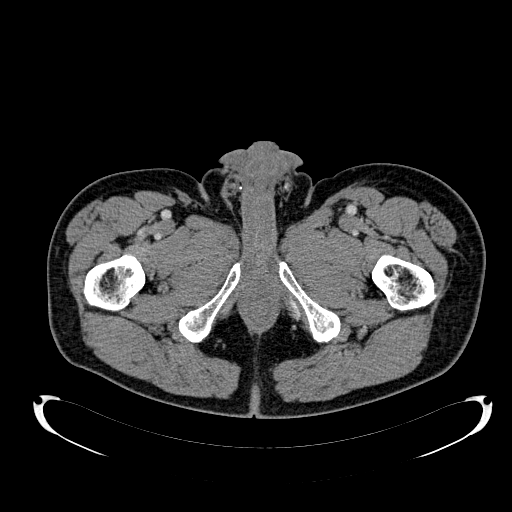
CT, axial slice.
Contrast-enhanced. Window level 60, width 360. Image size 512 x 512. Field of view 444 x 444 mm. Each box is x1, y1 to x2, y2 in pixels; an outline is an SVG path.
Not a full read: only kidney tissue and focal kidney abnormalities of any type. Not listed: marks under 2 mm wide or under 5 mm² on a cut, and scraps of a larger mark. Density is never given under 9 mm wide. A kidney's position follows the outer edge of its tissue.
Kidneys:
The slice lies below the level of the kidneys, by roughly 22 cm; no kidney tissue is cut.